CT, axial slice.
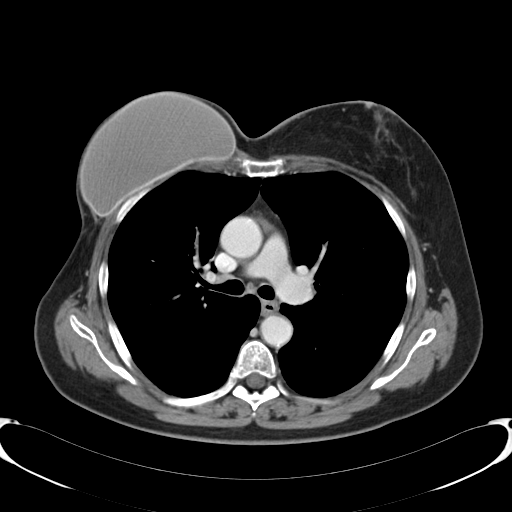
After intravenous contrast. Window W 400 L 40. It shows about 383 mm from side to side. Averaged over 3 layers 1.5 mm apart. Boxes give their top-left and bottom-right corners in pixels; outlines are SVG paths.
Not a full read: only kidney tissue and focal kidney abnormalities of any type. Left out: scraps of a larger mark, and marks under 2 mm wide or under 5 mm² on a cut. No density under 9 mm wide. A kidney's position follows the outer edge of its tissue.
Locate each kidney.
This slice is roughly 16 cm above the level of the kidneys and shows no kidney.
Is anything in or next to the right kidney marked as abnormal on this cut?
No.
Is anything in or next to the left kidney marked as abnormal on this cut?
No.